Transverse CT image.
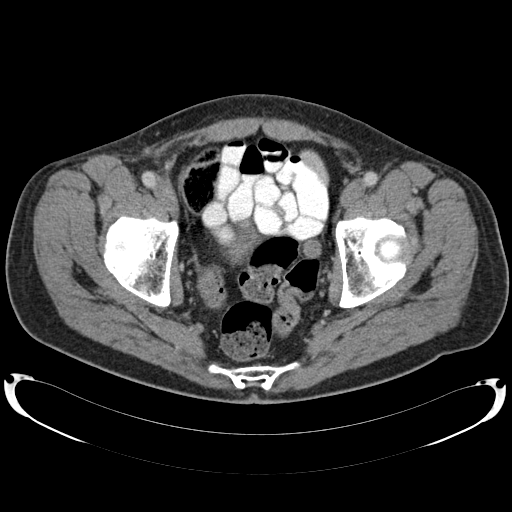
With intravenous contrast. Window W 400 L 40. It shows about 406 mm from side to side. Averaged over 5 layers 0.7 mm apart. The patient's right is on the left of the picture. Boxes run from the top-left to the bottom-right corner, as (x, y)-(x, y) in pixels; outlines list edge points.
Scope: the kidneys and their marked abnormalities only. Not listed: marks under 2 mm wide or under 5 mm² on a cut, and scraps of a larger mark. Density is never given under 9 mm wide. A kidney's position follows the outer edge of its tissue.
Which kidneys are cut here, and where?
No kidney is on this slice, which lies about 15 cm below the level of the kidneys.
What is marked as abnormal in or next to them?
None.